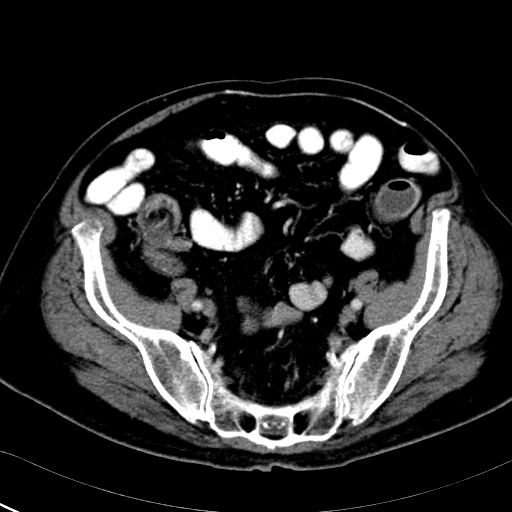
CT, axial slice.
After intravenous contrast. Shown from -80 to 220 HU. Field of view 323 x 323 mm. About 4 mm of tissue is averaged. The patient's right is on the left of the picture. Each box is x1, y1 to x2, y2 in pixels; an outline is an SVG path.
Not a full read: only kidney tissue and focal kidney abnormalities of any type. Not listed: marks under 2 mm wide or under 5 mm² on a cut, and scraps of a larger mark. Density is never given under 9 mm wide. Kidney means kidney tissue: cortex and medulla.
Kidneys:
This slice is roughly 9 cm below the level of the kidneys and shows no kidney.